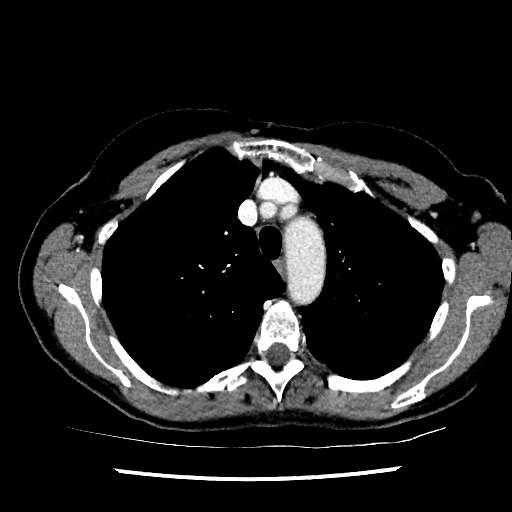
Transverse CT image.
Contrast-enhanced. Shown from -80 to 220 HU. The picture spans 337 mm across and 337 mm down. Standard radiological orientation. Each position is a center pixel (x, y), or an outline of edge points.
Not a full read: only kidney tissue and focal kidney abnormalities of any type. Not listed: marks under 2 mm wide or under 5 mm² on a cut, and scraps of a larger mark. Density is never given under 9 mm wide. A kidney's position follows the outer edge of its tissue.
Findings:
This slice is about 21 cm above the level of the kidneys and shows no kidney.